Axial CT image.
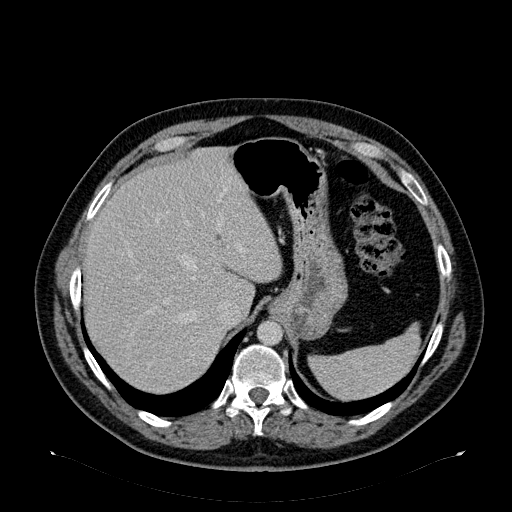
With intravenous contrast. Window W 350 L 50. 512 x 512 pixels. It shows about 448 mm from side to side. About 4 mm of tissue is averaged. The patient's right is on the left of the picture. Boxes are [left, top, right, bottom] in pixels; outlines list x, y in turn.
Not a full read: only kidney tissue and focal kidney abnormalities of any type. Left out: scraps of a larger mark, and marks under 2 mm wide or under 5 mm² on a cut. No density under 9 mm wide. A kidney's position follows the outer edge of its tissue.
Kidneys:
The slice lies above the level of the kidneys, by roughly 3 cm; no kidney tissue is cut.